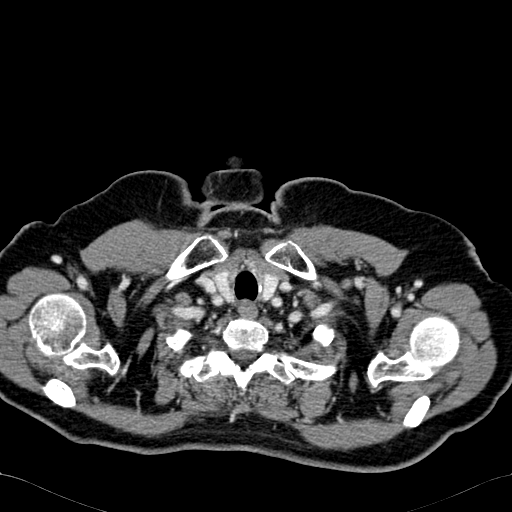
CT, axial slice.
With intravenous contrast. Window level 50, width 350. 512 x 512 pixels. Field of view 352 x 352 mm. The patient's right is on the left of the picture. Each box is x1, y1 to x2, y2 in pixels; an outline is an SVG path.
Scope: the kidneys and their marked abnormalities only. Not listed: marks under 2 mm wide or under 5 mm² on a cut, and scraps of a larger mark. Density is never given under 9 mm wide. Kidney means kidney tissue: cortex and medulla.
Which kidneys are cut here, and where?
This slice is about 25 cm above the level of the kidney and shows no kidney.
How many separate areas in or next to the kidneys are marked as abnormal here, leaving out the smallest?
None.